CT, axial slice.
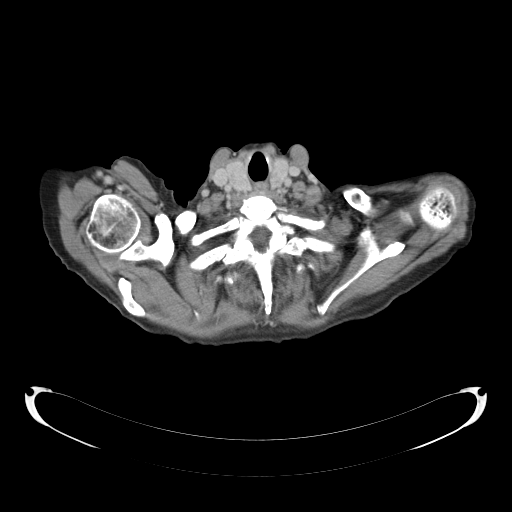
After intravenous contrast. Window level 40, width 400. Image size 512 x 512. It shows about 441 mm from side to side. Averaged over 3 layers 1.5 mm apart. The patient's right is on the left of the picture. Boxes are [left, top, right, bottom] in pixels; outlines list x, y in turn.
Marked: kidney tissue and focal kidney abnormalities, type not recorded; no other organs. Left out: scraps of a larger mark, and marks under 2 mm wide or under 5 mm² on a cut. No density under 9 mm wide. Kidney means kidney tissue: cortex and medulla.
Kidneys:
This slice is roughly 23 cm above the level of the kidneys and shows no kidney.